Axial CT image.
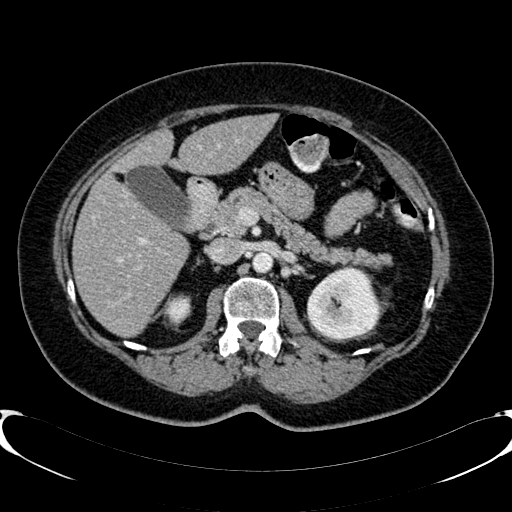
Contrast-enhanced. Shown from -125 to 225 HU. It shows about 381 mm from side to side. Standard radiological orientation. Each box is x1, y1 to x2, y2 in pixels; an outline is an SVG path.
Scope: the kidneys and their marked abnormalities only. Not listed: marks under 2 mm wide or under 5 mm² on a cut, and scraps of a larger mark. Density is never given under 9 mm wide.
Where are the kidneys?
The right renal parenchyma is at x1=163 y1=295 x2=191 y2=325. Left kidney tissue: x1=305 y1=267 x2=381 y2=344; the slice crosses its upper pole.
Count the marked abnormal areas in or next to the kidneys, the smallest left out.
None to list on this cut.
No focal abnormality is recorded in the right kidney on this cut.